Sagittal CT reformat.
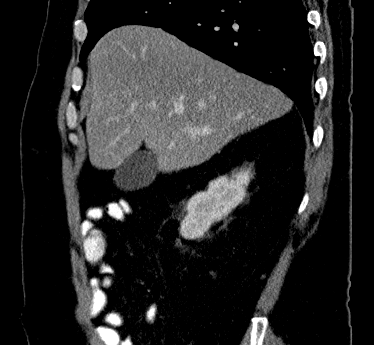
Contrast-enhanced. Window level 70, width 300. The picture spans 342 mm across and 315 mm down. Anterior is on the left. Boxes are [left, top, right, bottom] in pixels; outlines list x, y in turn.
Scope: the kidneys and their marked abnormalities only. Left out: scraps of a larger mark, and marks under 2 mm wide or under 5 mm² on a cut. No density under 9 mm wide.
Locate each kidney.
Right kidney tissue: [177, 167, 253, 242].
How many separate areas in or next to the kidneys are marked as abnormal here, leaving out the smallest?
None.
The right kidney shows no marked abnormality here.